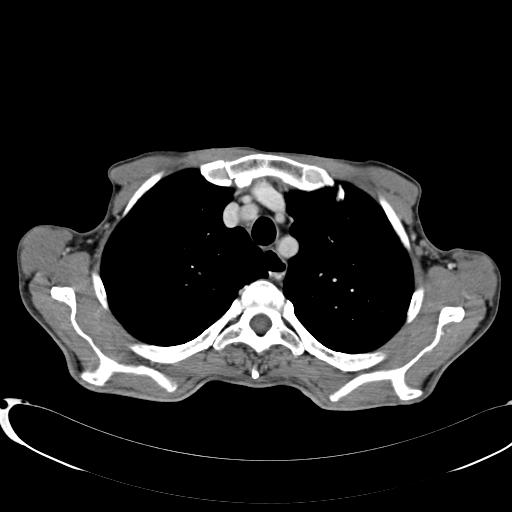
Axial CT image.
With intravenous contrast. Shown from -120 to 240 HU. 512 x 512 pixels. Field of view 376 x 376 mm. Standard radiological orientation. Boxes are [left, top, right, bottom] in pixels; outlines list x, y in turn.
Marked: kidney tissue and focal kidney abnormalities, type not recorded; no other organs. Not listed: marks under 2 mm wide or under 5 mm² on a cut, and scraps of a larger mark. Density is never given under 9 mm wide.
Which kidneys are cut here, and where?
No kidney is on this slice, which lies roughly 21 cm above the level of the kidneys.
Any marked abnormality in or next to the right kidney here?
No.
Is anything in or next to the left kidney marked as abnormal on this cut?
No.